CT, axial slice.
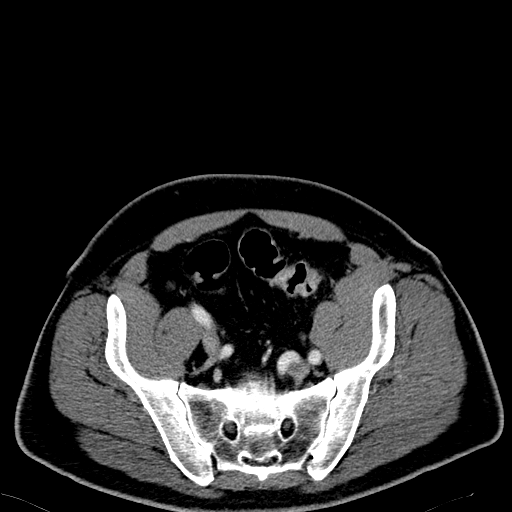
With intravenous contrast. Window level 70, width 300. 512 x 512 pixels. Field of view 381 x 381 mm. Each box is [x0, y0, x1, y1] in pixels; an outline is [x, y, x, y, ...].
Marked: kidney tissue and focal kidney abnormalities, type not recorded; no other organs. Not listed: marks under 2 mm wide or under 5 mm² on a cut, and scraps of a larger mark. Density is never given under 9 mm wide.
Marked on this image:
No kidney is on this slice, which lies about 12 cm below the level of the kidneys.